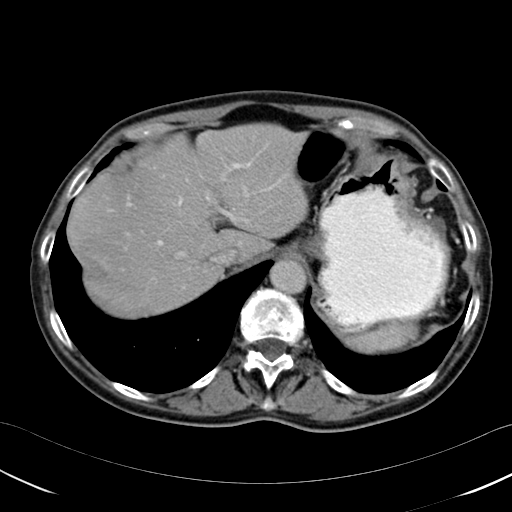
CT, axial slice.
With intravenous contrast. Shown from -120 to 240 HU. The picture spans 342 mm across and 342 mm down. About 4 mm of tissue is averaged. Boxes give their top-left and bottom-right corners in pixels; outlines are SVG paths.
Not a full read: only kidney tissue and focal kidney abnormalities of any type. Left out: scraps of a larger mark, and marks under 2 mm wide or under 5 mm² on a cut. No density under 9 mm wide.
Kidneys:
The slice lies above the level of the kidneys, by roughly 4 cm; no kidney tissue is cut.